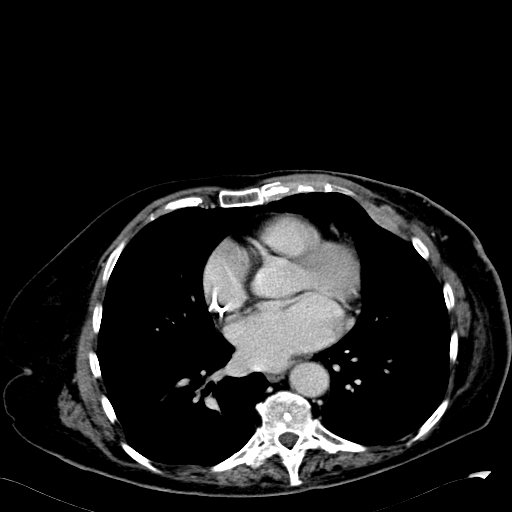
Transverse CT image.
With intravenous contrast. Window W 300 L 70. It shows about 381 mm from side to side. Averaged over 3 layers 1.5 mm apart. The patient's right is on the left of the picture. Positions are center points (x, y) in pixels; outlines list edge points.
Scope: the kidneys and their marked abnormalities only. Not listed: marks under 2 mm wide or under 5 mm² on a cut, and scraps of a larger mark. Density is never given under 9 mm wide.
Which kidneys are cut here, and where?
The slice lies above the level of the kidneys, by about 7 cm; no kidney tissue is cut.
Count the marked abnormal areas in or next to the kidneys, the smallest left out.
None.